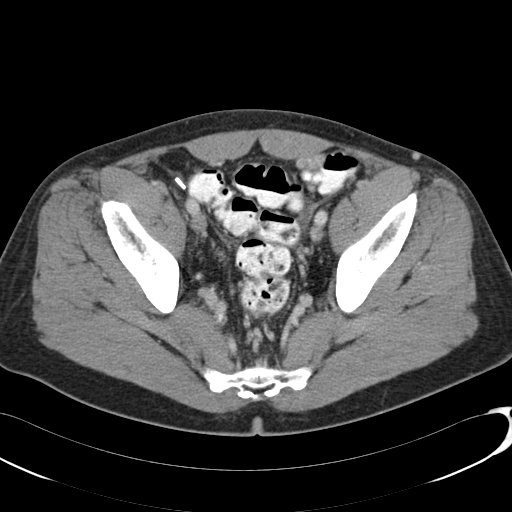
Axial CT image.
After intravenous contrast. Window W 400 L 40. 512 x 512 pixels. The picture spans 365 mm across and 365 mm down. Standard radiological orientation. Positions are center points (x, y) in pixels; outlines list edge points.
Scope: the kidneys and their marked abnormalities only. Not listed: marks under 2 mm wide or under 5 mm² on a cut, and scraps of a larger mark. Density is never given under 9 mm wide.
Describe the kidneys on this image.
This slice is about 15 cm below the level of the kidneys and shows no kidney.